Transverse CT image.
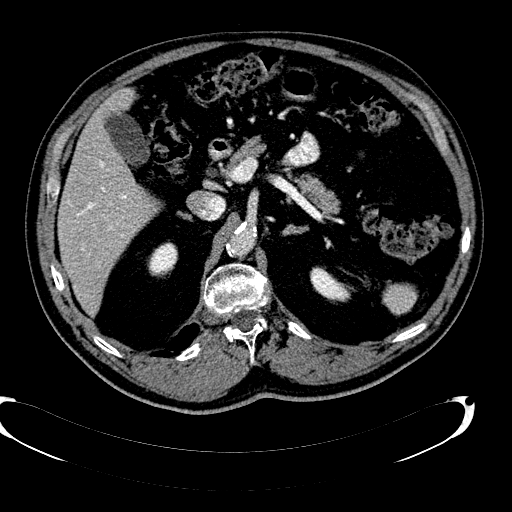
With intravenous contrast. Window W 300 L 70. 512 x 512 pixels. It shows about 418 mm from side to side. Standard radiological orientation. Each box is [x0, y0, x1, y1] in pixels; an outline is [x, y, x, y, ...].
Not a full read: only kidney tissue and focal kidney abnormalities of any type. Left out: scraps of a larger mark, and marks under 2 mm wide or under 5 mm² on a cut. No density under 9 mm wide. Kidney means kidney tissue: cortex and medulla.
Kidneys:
Right kidney tissue: outline [165, 244, 173, 244, 175, 246, 176, 250, 178, 251, 178, 257, 176, 258, 176, 262, 174, 264, 174, 266, 170, 268, 168, 271, 161, 272, 157, 274, 152, 273, 151, 270, 149, 269, 149, 261, 151, 260, 151, 257, 153, 255, 154, 251, 158, 249, 160, 246], cut through its upper pole. Left kidney tissue: outline [315, 267, 320, 267, 325, 269, 338, 282, 342, 283, 348, 289, 349, 298, 347, 300, 328, 299, 325, 296, 318, 293, 315, 289, 314, 285, 312, 284, 310, 277, 312, 269], cut through its upper pole.
No lesion is recorded in either kidney on this cut.